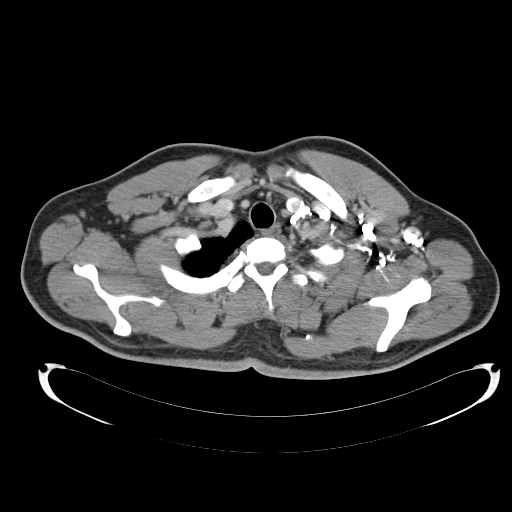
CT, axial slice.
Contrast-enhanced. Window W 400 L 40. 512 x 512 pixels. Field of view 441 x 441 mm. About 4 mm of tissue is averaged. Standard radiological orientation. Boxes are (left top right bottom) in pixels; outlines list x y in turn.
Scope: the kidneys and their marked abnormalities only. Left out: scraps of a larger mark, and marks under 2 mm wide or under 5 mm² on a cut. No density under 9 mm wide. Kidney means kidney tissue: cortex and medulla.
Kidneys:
No kidney is on this slice, which lies roughly 23 cm above the level of the kidneys.